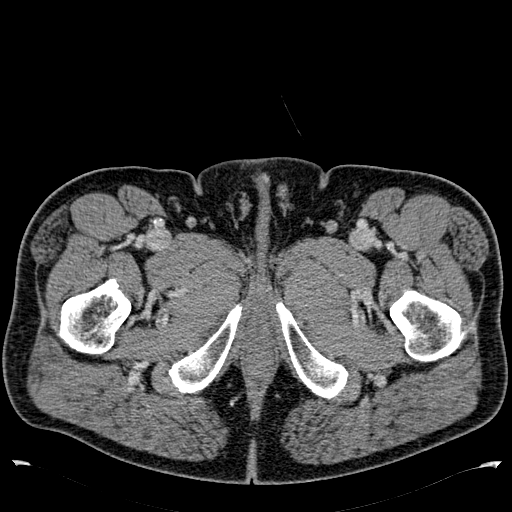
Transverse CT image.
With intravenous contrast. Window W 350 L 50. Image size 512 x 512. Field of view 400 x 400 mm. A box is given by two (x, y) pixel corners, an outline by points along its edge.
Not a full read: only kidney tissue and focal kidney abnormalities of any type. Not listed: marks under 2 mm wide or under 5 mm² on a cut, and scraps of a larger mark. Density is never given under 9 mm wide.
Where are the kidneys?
The slice lies below the level of the kidneys, by roughly 23 cm; no kidney tissue is cut.
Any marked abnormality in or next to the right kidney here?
No.
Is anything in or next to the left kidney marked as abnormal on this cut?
No.